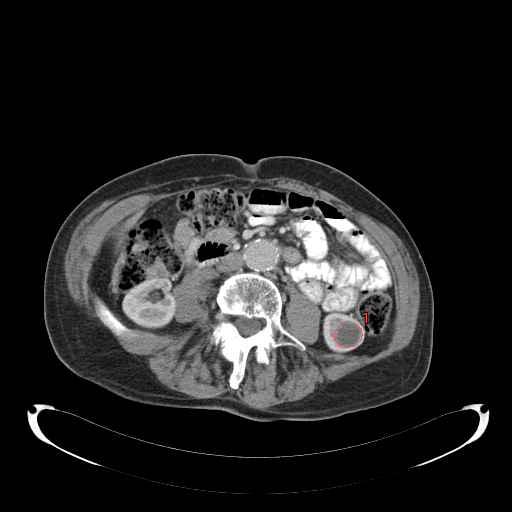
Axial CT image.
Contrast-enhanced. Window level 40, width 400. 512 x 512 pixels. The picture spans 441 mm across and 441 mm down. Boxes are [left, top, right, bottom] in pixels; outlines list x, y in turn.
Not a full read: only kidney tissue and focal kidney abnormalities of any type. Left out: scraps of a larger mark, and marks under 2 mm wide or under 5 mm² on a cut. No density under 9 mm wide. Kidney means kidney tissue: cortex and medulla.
Right kidney [121, 275, 177, 331]. The left renal parenchyma is at [321, 311, 367, 354], cut through its lower pole.
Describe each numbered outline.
1. Focal lesion of the left kidney, 22 x 19 mm, about 15 HU inside, near water density, lower than the kidney tissue beside it (about 105 HU).
Marked but not outlined on the picture:
Right renal focal lesion, at [164, 282, 170, 288]; under 5 mm on this cut.